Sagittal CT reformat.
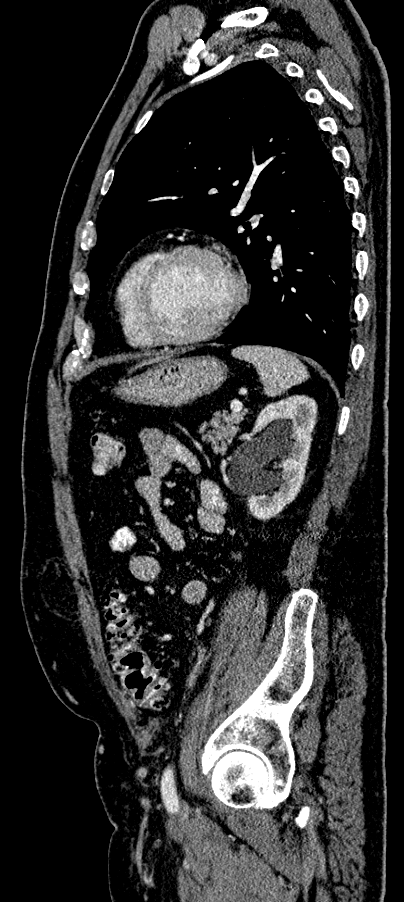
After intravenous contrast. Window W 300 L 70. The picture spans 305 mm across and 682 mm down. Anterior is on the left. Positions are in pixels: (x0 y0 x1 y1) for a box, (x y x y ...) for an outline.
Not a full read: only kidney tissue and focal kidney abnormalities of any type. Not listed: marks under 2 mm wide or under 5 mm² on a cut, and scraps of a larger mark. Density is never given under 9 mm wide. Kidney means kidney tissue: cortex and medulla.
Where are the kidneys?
The left renal parenchyma is at (246 393 319 522).
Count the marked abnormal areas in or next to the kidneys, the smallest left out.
None.
The left kidney shows no marked focal abnormality here.